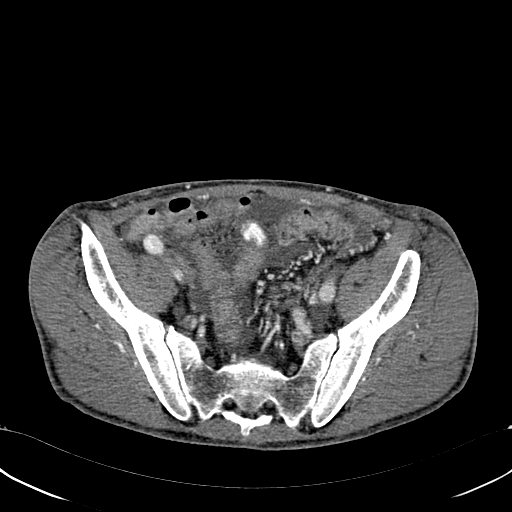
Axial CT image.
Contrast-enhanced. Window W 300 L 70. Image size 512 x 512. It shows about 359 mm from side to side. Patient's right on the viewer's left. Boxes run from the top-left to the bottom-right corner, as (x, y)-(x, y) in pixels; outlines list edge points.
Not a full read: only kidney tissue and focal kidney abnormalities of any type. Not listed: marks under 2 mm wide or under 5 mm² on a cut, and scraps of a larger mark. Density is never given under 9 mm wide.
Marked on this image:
This slice is roughly 9 cm below the level of the kidney and shows no kidney.